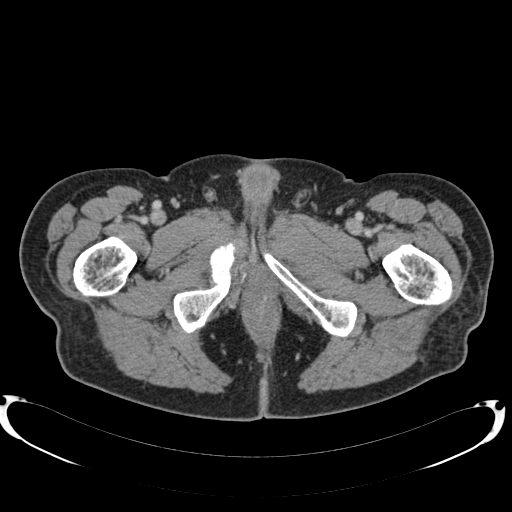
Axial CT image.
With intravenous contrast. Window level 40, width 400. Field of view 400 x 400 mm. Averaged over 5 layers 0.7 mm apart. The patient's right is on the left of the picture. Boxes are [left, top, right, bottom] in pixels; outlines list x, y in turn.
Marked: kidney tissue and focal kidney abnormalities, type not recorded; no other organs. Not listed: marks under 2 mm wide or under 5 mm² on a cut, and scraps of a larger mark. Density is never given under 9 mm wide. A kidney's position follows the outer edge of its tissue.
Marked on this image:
This slice is about 22 cm below the level of the kidneys and shows no kidney.